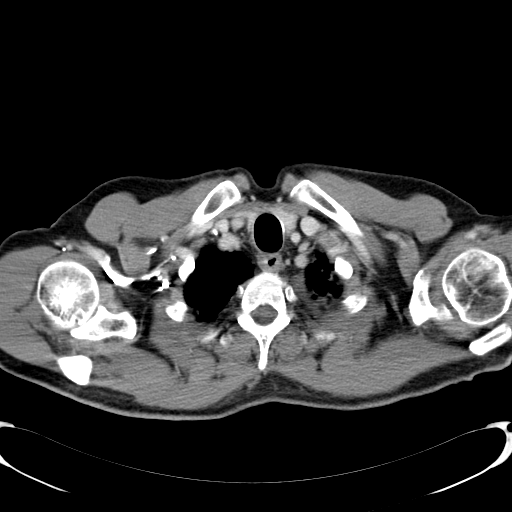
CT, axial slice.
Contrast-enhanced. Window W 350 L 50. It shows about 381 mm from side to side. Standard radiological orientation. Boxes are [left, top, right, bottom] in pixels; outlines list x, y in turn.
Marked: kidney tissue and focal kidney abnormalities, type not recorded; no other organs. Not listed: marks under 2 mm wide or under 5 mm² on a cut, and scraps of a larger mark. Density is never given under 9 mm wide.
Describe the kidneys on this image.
The slice lies above the level of the kidneys, by about 27 cm; no kidney tissue is cut.